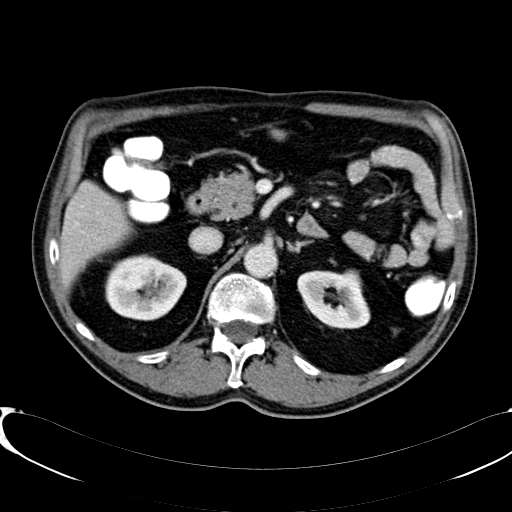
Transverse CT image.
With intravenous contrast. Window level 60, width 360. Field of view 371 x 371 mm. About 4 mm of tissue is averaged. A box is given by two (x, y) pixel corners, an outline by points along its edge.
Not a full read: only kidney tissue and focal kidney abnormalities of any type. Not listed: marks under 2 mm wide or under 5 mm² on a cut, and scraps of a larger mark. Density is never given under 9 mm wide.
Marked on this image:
Right kidney (106, 255)-(189, 323). Left kidney (295, 268)-(372, 330).
No focal abnormality is marked in either kidney on this image.